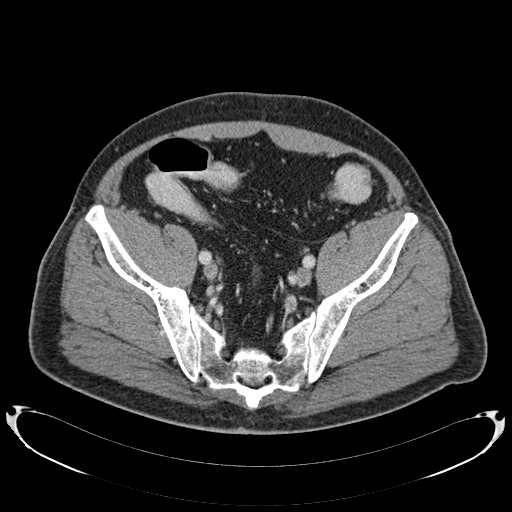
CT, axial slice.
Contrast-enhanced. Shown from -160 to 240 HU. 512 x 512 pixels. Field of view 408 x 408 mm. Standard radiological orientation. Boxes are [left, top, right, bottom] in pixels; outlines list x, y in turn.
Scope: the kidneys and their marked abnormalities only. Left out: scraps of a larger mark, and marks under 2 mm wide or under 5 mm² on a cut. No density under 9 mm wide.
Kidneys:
This slice is roughly 7 cm below the level of the kidneys and shows no kidney.